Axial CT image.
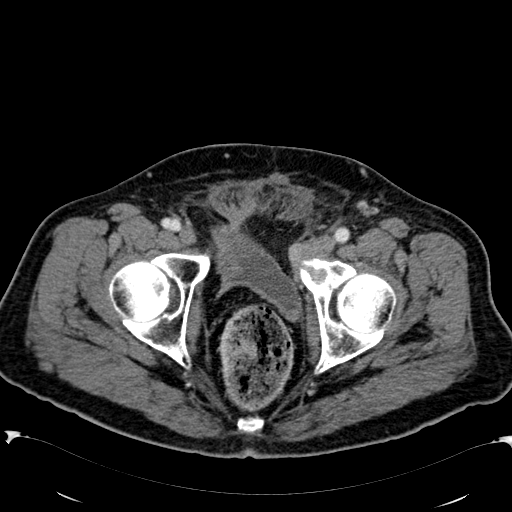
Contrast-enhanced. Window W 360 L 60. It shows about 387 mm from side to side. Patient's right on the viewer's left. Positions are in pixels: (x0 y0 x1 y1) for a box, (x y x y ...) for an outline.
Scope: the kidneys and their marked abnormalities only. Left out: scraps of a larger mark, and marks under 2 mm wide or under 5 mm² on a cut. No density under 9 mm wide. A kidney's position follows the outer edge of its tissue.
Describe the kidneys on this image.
The slice lies below the level of the kidneys, by about 17 cm; no kidney tissue is cut.